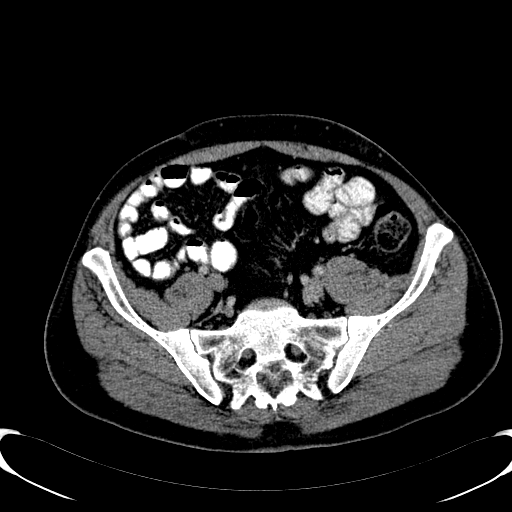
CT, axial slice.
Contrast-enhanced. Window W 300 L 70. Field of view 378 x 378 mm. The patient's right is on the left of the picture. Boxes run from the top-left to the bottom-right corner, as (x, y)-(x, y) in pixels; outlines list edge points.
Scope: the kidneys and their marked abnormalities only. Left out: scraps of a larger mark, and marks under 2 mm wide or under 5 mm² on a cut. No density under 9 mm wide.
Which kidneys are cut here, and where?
The slice lies below the level of the kidney, by about 6 cm; no kidney tissue is cut.
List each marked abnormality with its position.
None.